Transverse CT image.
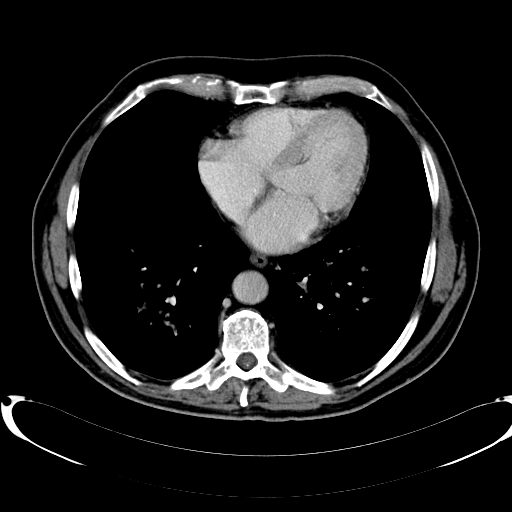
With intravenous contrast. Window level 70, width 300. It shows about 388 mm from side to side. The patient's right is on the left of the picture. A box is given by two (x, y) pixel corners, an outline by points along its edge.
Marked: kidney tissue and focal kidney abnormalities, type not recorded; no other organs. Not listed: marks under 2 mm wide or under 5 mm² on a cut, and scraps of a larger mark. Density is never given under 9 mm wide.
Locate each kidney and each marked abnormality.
The slice lies above the level of the kidneys, by about 12 cm; no kidney tissue is cut.